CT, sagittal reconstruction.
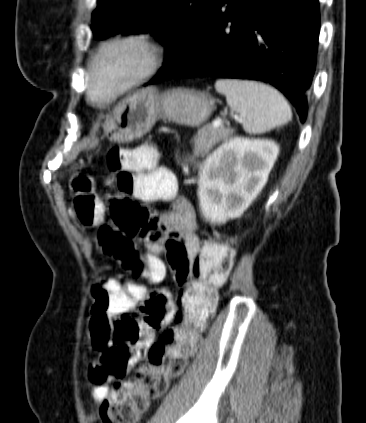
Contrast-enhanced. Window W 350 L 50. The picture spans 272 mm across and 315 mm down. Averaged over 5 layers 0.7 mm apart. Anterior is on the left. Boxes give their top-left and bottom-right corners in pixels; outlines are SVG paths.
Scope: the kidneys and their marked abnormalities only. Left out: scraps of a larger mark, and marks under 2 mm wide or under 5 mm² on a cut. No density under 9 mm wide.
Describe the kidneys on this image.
The left renal parenchyma is at x1=197 y1=135 x2=281 y2=224.
No focal abnormality is marked in the left kidney on this image.